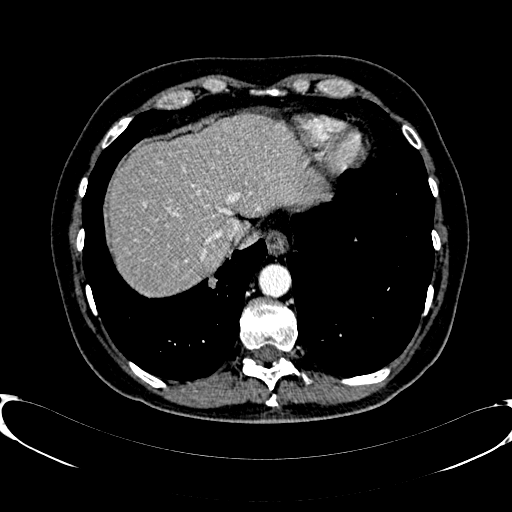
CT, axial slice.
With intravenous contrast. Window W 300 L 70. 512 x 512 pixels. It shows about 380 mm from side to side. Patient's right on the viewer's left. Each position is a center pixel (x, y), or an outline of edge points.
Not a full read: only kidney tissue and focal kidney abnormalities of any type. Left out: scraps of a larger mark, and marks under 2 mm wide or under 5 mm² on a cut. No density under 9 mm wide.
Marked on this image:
This slice is about 7 cm above the level of the kidneys and shows no kidney.